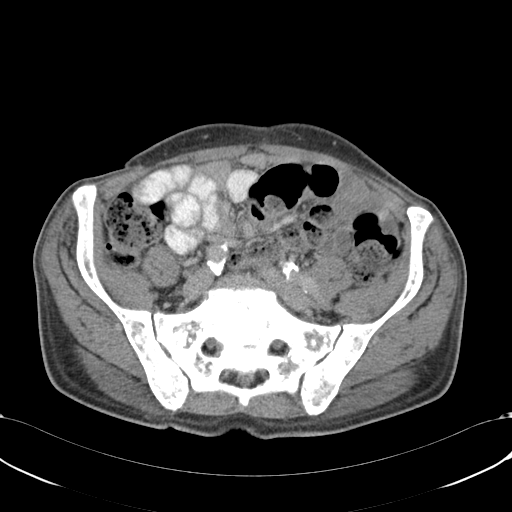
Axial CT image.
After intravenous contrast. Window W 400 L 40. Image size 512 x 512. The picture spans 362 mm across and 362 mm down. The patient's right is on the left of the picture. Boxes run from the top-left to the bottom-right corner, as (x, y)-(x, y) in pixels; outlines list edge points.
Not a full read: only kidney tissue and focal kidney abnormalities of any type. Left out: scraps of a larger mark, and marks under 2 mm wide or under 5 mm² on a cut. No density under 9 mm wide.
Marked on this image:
No kidney is on this slice, which lies about 6 cm below the level of the kidneys.